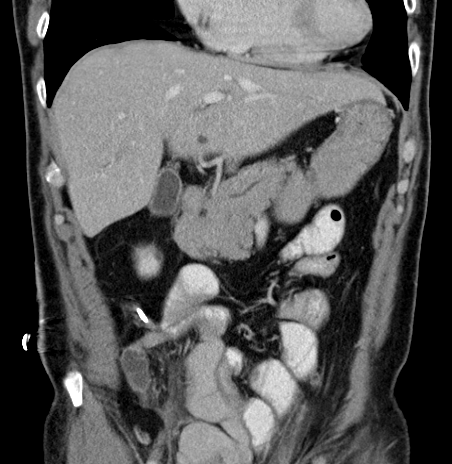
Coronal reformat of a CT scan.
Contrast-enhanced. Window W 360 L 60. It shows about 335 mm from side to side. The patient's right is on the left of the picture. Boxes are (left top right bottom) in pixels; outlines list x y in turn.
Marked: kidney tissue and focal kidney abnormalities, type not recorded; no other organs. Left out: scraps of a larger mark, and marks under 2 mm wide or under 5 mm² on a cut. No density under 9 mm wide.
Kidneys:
Right kidney tissue: (133 244 163 280). The left kidney is not seen on this cut.
[{"finding": "abnormality", "kidney": "right", "site": "medial part", "size": "6 mm", "location": "(154 251 164 261)"}]